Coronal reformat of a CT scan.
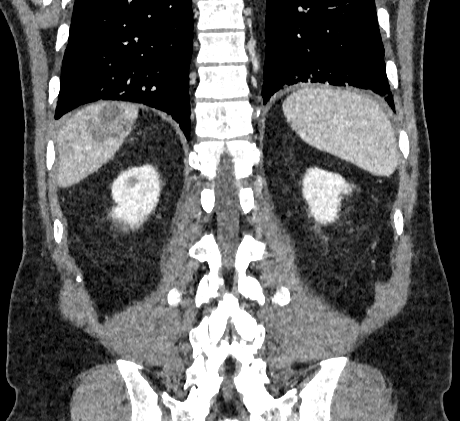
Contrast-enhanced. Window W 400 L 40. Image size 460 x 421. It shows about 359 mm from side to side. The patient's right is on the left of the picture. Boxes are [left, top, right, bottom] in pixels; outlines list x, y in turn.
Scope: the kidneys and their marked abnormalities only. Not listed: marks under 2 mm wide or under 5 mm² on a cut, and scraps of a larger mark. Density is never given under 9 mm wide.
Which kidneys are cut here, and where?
The right renal parenchyma is at [108, 163, 162, 231]. Left kidney tissue: [302, 166, 352, 226].
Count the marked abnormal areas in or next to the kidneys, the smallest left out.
None.
No focal abnormality is marked in either kidney on this image.